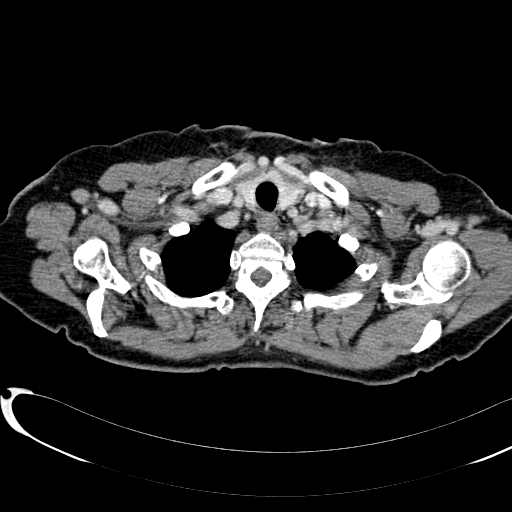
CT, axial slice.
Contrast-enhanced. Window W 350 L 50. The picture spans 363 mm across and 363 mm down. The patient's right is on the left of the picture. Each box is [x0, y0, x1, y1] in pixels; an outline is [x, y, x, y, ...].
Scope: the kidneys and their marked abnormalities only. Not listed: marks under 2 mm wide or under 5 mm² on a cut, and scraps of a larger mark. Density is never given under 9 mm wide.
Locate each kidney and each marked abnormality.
No kidney is on this slice, which lies about 24 cm above the level of the kidneys.